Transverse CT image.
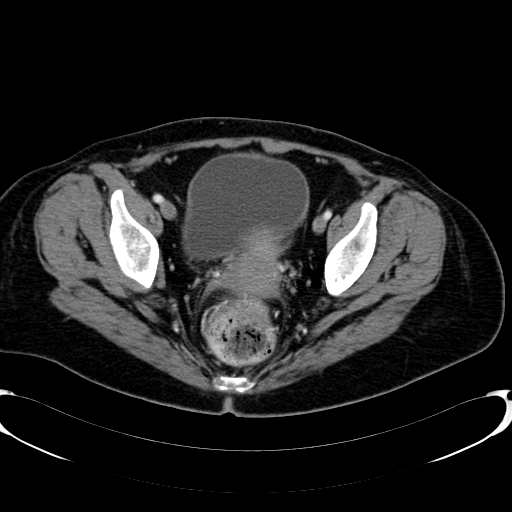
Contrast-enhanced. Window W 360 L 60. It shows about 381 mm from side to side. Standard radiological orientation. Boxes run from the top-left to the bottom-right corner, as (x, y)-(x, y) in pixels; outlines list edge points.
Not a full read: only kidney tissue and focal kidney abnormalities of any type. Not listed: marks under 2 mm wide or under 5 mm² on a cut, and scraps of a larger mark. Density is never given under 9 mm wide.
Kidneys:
No kidney is on this slice, which lies roughly 13 cm below the level of the kidneys.